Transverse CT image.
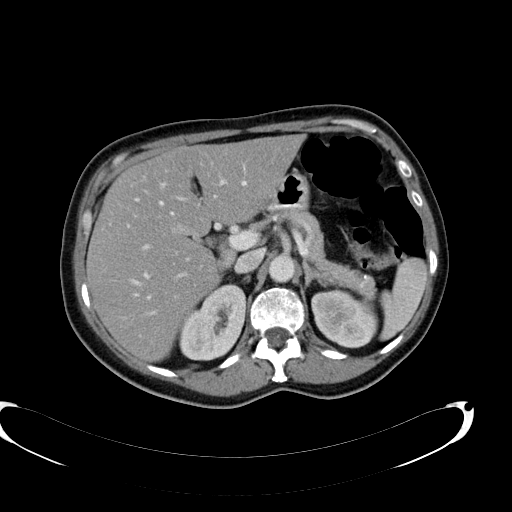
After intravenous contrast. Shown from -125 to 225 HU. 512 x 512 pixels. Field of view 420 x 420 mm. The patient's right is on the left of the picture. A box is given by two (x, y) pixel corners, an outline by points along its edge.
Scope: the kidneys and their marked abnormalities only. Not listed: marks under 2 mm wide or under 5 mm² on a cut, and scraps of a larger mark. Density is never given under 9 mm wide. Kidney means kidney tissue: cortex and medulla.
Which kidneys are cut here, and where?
Right kidney (178, 284)-(248, 362). Left kidney (310, 289)-(379, 350), cut through its upper third.
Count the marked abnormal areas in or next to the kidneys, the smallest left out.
None.
No lesion is recorded in either kidney on this cut.